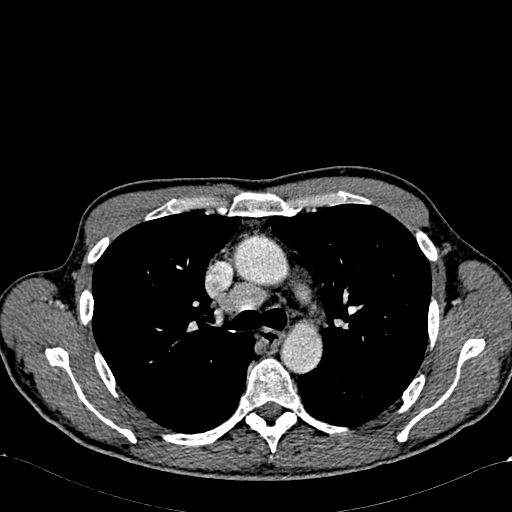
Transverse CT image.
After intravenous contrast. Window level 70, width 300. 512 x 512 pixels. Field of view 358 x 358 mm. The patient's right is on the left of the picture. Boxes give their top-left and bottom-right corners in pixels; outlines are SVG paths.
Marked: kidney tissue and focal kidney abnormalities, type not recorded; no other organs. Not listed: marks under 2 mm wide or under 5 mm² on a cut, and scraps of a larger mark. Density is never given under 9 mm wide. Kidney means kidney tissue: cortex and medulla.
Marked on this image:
No kidney is on this slice, which lies roughly 18 cm above the level of the kidney.